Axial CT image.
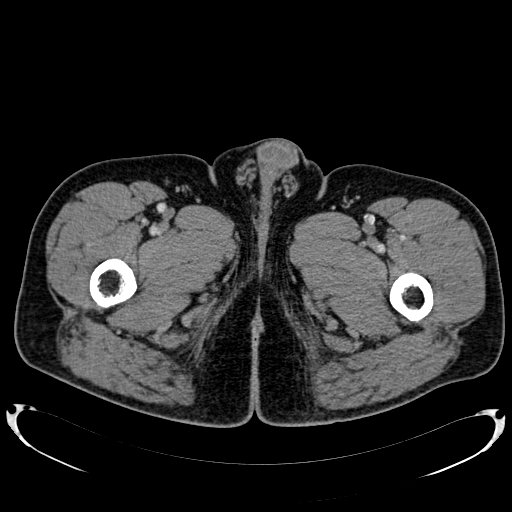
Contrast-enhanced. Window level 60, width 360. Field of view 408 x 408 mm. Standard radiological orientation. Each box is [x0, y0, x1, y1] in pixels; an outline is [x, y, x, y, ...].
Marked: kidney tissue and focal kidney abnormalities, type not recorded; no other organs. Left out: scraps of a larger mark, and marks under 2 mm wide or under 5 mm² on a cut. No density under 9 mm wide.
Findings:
This slice is roughly 22 cm below the level of the kidneys and shows no kidney.